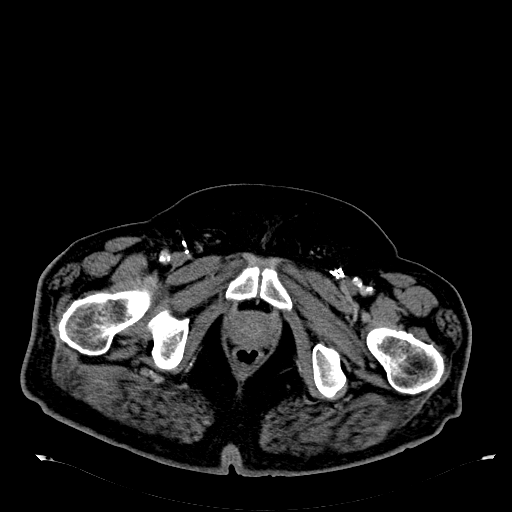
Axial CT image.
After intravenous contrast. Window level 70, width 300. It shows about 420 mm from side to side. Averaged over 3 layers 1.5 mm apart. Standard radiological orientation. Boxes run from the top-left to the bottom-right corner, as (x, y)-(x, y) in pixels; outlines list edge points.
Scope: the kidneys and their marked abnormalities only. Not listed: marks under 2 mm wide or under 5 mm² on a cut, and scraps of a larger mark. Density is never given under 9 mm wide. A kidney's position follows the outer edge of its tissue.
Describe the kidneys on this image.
This slice is roughly 22 cm below the level of the kidneys and shows no kidney.